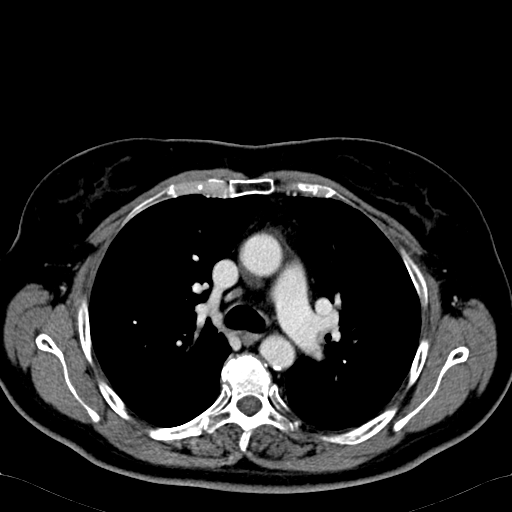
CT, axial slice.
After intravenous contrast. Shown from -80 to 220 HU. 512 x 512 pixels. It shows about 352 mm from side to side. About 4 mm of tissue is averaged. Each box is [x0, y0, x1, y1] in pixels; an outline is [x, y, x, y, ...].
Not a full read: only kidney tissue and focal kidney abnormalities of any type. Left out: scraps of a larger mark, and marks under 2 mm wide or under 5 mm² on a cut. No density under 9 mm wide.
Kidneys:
This slice is about 17 cm above the level of the kidney and shows no kidney.